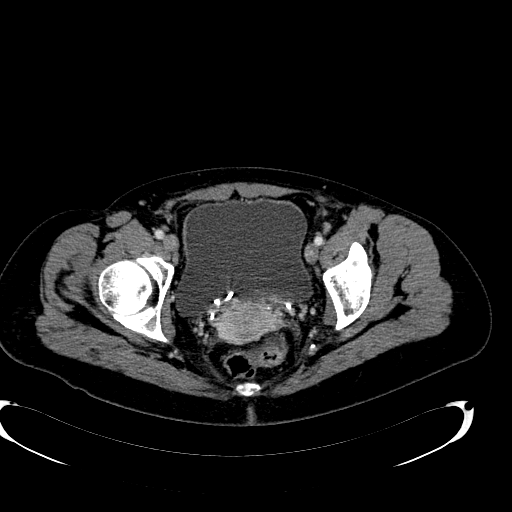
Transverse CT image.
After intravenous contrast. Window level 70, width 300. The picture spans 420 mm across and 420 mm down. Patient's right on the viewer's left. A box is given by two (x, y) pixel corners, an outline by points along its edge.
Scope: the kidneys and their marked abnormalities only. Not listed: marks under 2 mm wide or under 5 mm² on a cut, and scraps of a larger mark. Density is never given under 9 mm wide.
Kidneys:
The slice lies below the level of the kidneys, by about 16 cm; no kidney tissue is cut.